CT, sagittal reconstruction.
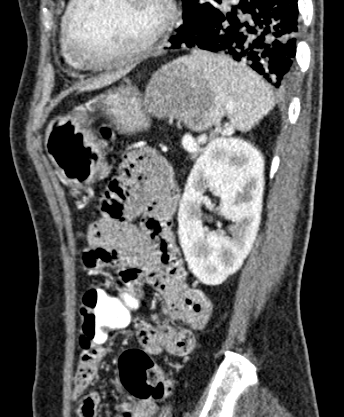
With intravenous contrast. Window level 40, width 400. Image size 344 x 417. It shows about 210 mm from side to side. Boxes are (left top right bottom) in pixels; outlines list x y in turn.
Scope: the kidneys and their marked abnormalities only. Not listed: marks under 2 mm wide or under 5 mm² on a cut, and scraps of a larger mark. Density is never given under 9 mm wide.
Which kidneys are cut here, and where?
Left kidney tissue: (176 134 267 287).
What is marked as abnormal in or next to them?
The left kidney shows no marked focal lesion here.